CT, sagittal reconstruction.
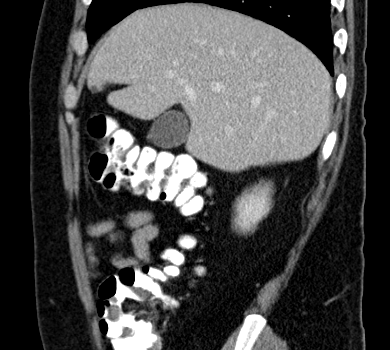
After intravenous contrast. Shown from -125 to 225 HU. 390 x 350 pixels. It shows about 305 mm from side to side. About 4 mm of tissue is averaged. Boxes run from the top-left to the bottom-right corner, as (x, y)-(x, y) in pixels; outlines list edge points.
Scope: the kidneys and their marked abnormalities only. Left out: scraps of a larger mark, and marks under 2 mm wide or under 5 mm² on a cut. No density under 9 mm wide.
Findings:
Right kidney (234, 187)-(271, 232).
No focal abnormality is marked in the right kidney on this image.